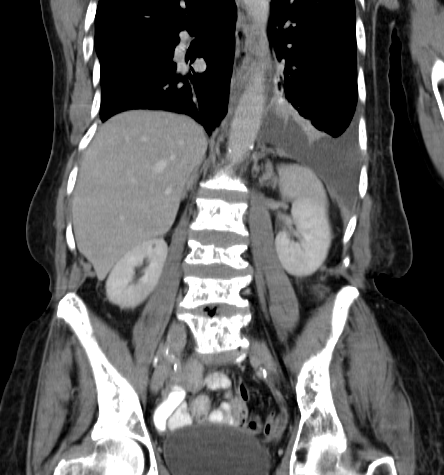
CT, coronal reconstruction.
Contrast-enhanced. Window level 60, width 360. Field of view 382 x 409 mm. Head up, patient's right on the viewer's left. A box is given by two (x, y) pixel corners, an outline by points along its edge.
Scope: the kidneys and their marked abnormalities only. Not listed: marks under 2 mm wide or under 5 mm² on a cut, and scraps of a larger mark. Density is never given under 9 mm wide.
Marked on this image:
Right kidney tissue: outline (150, 239) (164, 239) (168, 246) (167, 258) (156, 285) (156, 288) (142, 303) (133, 308) (121, 308) (111, 303) (106, 293) (106, 283) (114, 266) (126, 251). Left kidney tissue: outline (301, 197) (307, 197) (313, 200) (324, 209) (324, 211) (328, 215) (328, 220) (332, 228) (332, 243) (329, 248) (327, 257) (314, 274) (305, 277) (296, 277) (294, 275) (289, 275) (282, 265) (275, 248) (275, 239) (276, 235) (280, 230) (288, 231) (294, 230) (296, 228) (296, 224) (293, 219) (291, 208) (293, 201) (296, 198).
The left kidney shows no marked abnormality here.